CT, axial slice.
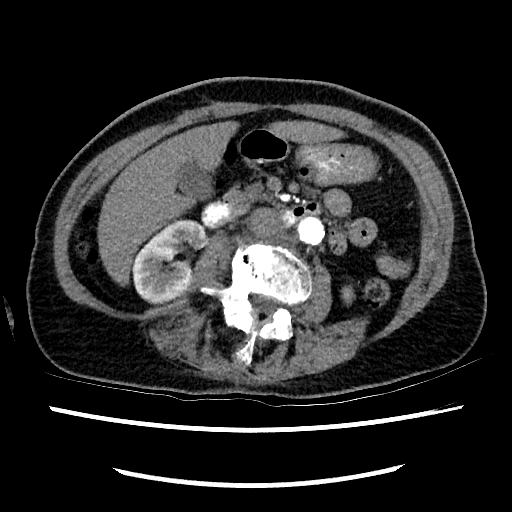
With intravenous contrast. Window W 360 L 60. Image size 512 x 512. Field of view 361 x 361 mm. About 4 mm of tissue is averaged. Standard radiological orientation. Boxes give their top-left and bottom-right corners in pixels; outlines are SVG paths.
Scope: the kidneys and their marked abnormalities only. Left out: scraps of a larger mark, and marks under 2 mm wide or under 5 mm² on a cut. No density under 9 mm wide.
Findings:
Right kidney x1=131 y1=218 x2=209 y2=305; the slice crosses its middle third. The left renal parenchyma is at x1=341 y1=287 x2=354 y2=301.
No focal lesion is recorded in either kidney on this cut.